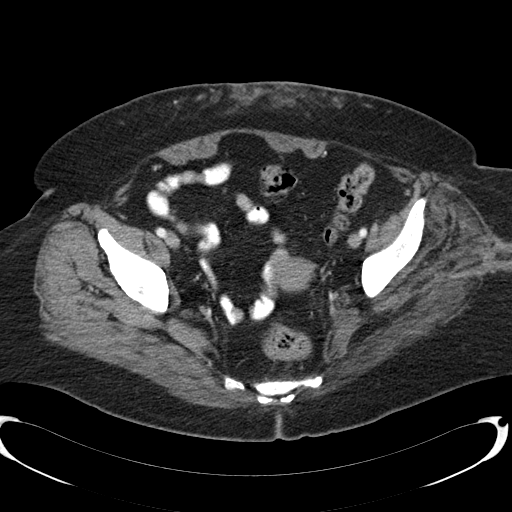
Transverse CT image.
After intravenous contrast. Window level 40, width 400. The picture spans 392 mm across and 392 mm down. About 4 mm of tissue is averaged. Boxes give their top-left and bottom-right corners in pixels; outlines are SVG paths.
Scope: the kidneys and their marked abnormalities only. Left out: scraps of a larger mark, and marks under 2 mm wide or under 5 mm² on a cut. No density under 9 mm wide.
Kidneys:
This slice is roughly 14 cm below the level of the kidneys and shows no kidney.